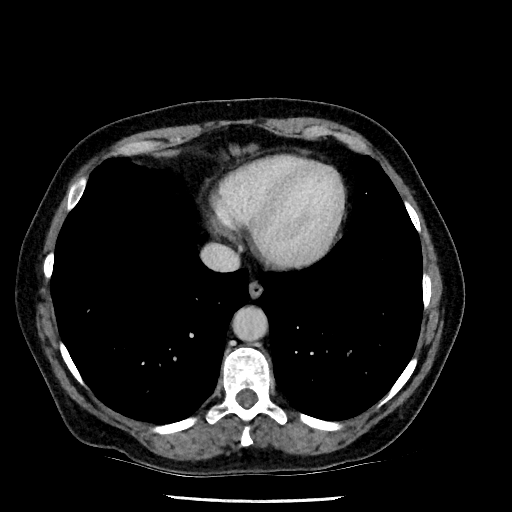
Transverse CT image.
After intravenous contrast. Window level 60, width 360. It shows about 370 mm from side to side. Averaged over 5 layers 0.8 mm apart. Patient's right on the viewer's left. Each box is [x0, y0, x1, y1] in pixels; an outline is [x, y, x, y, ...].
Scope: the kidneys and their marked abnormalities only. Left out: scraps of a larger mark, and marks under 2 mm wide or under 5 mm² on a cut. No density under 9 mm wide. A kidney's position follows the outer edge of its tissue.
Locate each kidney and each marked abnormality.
No kidney is on this slice, which lies roughly 6 cm above the level of the kidneys.